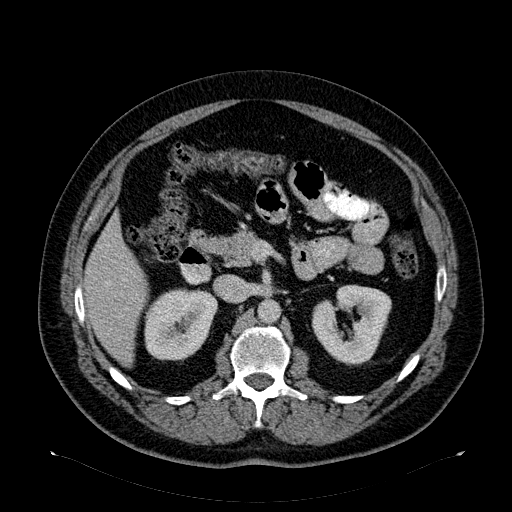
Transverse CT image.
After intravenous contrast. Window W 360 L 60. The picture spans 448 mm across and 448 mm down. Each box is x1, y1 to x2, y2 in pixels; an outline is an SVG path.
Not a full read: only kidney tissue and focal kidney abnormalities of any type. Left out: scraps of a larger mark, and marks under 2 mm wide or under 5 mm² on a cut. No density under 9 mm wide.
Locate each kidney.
Right kidney tissue: x1=144 y1=288 x2=219 y2=361; the slice crosses its upper pole. Left kidney tissue: x1=311 y1=283 x2=392 y2=366, cut through its mid portion.
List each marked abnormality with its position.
No abnormality is recorded in either kidney on this cut.